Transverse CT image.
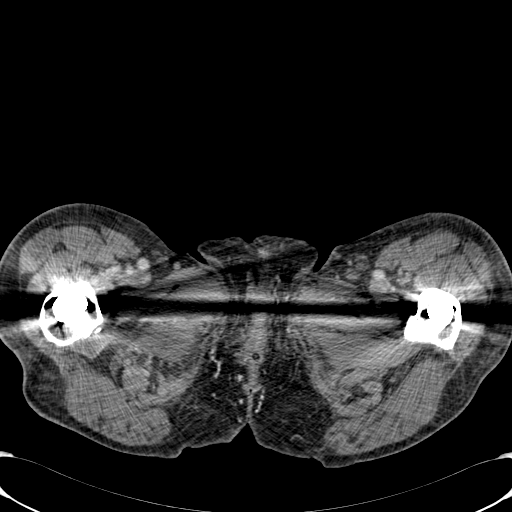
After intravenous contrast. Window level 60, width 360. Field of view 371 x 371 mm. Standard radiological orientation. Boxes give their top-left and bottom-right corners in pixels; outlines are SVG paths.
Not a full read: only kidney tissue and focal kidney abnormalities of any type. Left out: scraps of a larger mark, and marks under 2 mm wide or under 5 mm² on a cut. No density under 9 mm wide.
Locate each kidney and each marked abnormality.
This slice is roughly 22 cm below the level of the kidneys and shows no kidney.